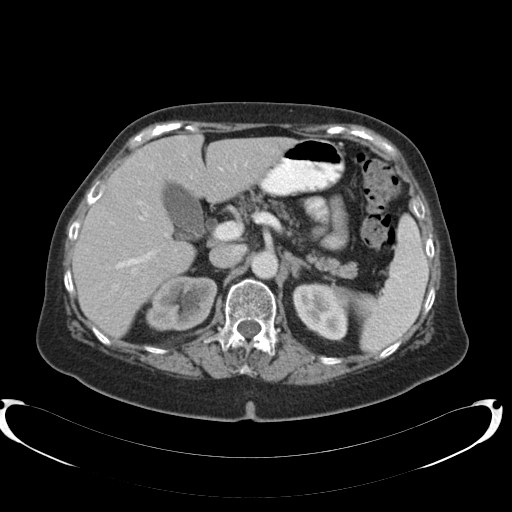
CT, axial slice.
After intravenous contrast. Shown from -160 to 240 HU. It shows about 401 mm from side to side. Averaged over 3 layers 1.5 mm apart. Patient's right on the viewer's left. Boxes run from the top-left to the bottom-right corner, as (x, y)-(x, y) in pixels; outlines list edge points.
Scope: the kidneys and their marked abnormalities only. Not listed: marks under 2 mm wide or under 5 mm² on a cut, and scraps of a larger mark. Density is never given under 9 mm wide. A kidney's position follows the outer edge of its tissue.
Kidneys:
Right kidney (145, 274)-(219, 333); the slice crosses its upper third. The left renal parenchyma is at (292, 281)-(349, 342), cut through its upper third.
No focal abnormality is marked in either kidney on this image.